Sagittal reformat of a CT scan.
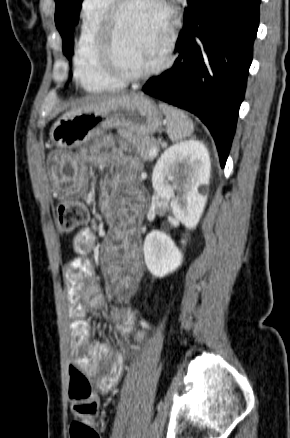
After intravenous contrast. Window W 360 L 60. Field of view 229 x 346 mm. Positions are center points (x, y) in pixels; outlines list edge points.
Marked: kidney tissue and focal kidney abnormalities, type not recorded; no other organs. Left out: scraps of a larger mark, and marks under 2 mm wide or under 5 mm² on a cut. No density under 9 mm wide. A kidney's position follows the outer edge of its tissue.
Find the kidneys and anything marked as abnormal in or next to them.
Left kidney tissue: in two parts, outline (155, 229) (167, 237) (173, 239) (175, 247) (181, 256) (181, 265) (179, 267) (175, 267) (173, 271) (170, 271) (164, 275) (154, 275) (146, 265) (144, 245) (146, 242) (147, 235) and outline (185, 140) (201, 140) (202, 145) (208, 150) (210, 159) (208, 184) (200, 184) (197, 189) (201, 196) (206, 197) (206, 201) (201, 216) (197, 221) (197, 224) (194, 229) (182, 224) (174, 216) (171, 202) (168, 199) (163, 199) (159, 197) (158, 194) (153, 190) (153, 171) (154, 167) (157, 164) (157, 161) (165, 150).
- 11 x 10 mm abnormality of the left kidney, posterior part, at center (203, 190); attenuation near 15 HU, near water density.